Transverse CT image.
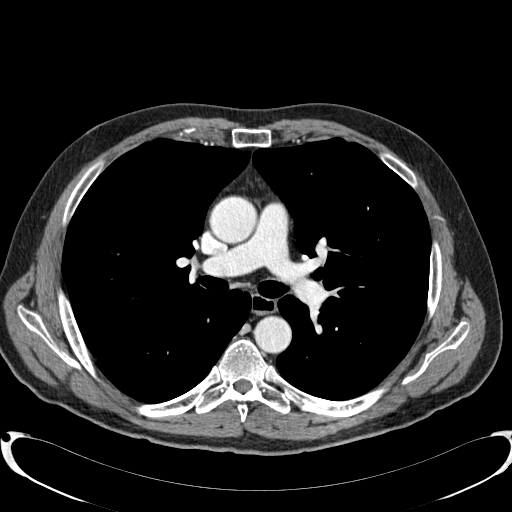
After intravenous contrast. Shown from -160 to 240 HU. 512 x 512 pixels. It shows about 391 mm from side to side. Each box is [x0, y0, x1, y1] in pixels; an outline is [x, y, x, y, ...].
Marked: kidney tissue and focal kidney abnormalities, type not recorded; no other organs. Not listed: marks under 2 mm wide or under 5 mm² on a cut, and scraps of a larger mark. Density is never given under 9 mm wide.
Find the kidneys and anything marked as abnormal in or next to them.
The slice lies above the level of the kidney, by about 18 cm; no kidney tissue is cut.